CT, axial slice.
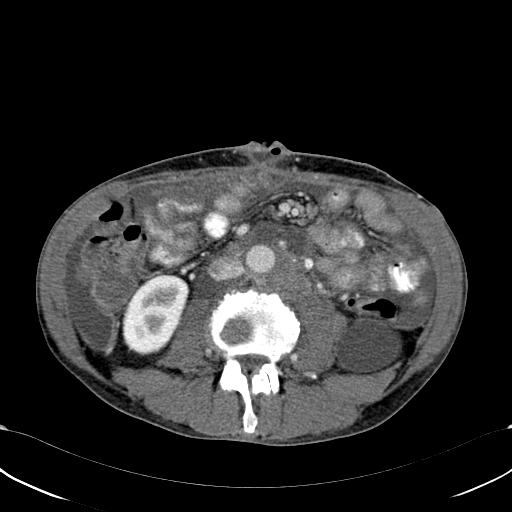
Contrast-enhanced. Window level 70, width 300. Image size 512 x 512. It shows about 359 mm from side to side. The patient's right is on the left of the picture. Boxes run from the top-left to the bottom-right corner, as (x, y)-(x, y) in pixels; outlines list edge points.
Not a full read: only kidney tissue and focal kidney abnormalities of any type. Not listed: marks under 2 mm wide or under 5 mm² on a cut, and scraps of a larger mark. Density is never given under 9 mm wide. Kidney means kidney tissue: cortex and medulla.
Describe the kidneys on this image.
Right kidney tissue: (122, 273)-(190, 357), at the level of its lower pole. No left kidney on this image.
No focal abnormality is marked in the right kidney on this image.